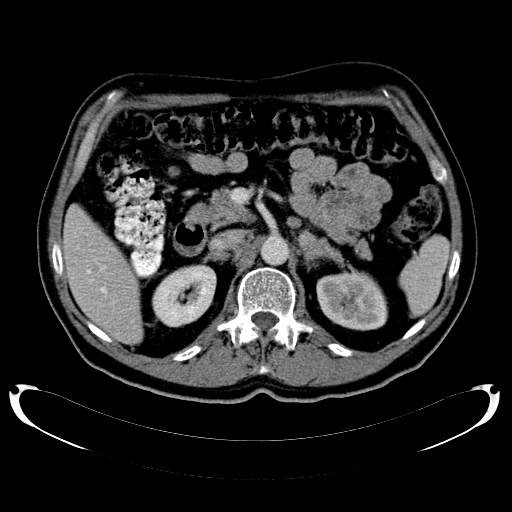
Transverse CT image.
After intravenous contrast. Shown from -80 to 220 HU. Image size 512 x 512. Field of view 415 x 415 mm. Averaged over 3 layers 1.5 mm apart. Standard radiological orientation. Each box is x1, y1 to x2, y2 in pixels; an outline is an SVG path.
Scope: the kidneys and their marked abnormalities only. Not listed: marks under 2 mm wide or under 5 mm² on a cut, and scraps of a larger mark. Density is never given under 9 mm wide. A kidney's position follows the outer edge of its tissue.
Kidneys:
Right kidney x1=151 y1=264 x2=219 y2=329. The left renal parenchyma is at x1=315 y1=271 x2=388 y2=333, at the level of its upper pole.
No focal abnormality is marked in either kidney on this image.